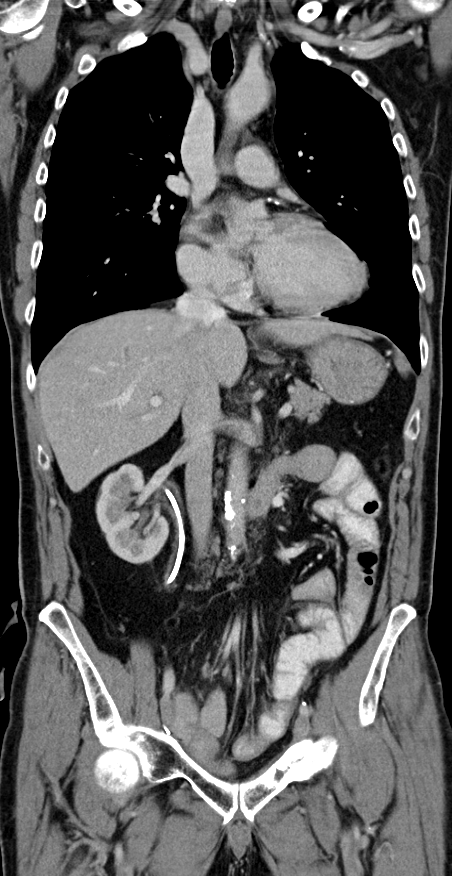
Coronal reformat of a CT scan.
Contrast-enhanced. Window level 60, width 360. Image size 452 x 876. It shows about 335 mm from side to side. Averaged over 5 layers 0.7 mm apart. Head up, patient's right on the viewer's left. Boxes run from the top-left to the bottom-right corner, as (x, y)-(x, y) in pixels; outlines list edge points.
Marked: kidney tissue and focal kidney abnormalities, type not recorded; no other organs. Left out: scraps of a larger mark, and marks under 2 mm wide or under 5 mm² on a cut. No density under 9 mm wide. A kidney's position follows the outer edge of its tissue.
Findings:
Right kidney tissue: outline (128, 463) (135, 464) (139, 467) (143, 477) (141, 486) (131, 495) (131, 500) (126, 508) (126, 510) (128, 512) (137, 514) (132, 527) (143, 536) (149, 530) (156, 519) (164, 518) (166, 519) (168, 524) (168, 537) (160, 552) (151, 562) (140, 564) (125, 561) (114, 553) (110, 548) (101, 526) (98, 522) (96, 511) (98, 497) (104, 479) (110, 473) (115, 471) (122, 465). The left renal fossa holds no kidney.
No focal abnormality is marked in the right kidney on this image.